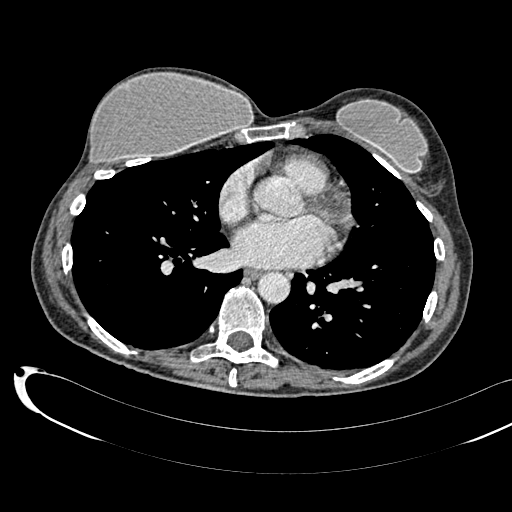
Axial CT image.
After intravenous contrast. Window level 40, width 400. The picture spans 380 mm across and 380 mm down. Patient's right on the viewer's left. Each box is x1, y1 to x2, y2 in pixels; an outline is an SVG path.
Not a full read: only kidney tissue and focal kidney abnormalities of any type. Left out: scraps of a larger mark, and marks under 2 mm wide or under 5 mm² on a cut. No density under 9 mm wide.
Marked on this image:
No kidney is on this slice, which lies about 9 cm above the level of the kidneys.